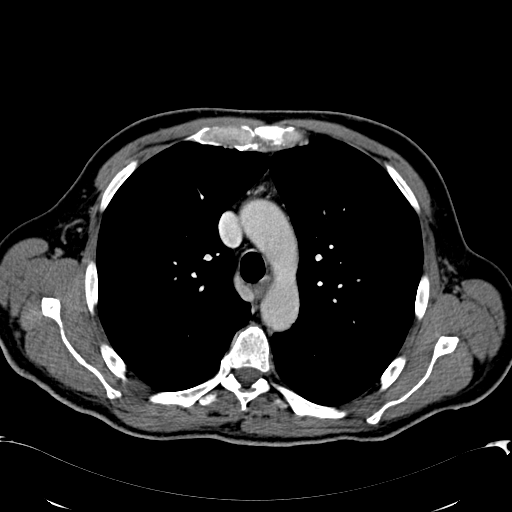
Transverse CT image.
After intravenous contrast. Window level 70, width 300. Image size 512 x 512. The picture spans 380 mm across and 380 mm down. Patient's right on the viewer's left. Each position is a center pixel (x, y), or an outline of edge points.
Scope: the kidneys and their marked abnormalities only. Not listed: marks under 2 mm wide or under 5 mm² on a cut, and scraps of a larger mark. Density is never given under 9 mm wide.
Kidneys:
No kidney is on this slice, which lies about 17 cm above the level of the kidneys.